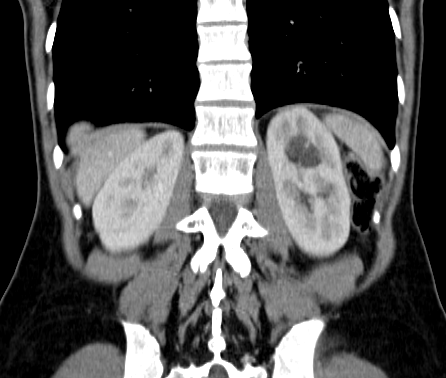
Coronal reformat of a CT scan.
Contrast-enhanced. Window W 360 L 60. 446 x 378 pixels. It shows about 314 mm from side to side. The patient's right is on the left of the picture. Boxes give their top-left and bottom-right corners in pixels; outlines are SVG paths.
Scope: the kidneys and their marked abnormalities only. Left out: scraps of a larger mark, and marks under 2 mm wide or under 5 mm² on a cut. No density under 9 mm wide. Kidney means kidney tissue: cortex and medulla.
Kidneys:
Right kidney tissue: x1=90 y1=128 x2=186 y2=252. Left kidney x1=264 y1=105 x2=352 y2=258.
No focal abnormality is marked in either kidney on this image.